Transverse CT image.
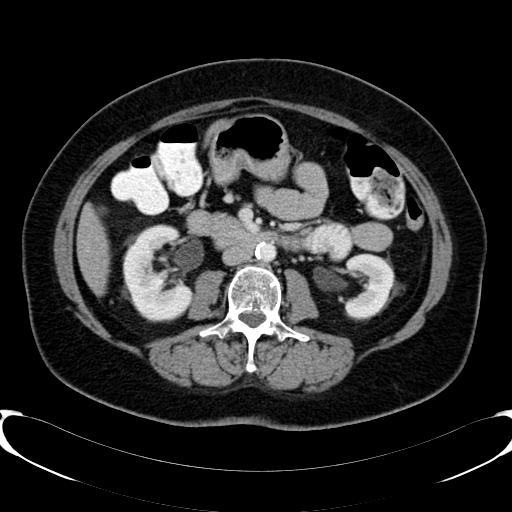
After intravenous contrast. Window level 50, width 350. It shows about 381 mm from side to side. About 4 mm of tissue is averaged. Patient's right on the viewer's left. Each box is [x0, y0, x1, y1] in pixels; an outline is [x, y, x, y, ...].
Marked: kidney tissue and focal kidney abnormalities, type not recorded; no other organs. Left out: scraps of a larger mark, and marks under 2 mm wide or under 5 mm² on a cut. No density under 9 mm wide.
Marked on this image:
Right kidney tissue: [121, 224, 193, 323]. Left kidney tissue: [343, 252, 396, 320].
No focal lesion is recorded in the right kidney on this cut.